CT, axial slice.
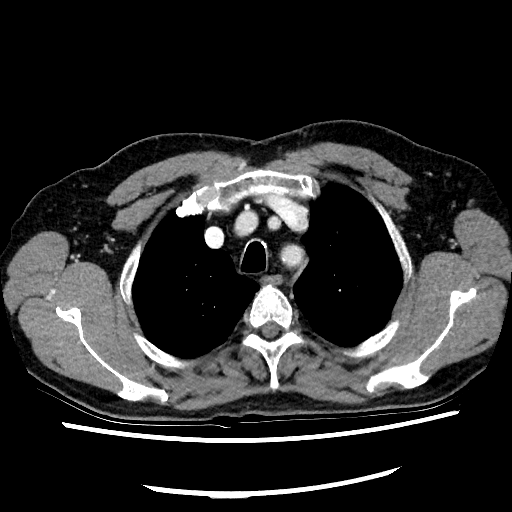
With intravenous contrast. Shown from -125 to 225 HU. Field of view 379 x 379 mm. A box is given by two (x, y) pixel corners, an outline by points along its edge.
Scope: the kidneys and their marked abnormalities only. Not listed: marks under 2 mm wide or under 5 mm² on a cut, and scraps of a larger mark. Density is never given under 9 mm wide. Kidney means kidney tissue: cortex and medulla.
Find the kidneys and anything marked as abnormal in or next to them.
This slice is about 24 cm above the level of the kidneys and shows no kidney.